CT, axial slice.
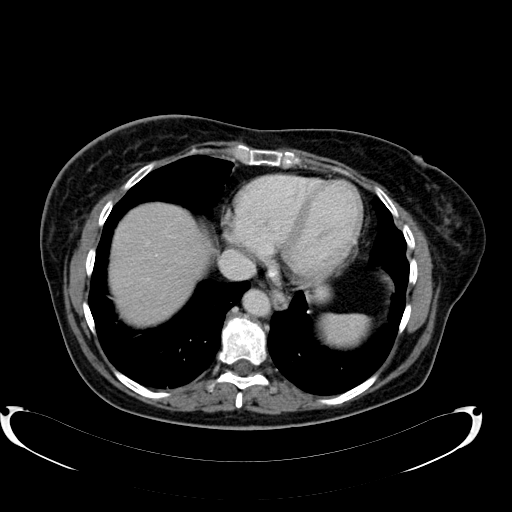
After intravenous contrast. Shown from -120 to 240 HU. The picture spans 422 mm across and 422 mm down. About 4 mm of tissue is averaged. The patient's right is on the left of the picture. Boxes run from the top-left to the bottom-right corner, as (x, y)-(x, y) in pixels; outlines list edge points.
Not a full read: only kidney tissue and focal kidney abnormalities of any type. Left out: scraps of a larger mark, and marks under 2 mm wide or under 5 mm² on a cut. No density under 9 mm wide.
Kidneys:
The slice lies above the level of the kidneys, by about 6 cm; no kidney tissue is cut.